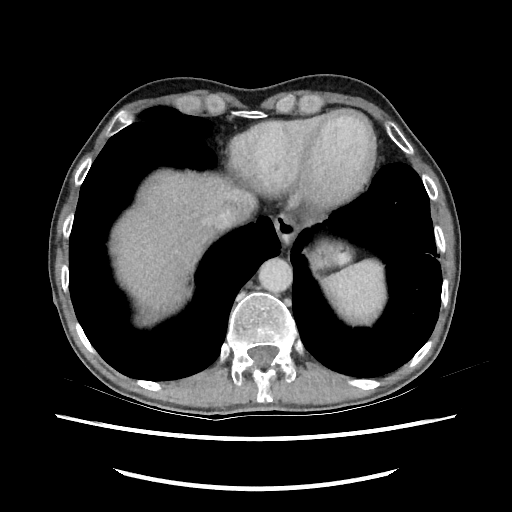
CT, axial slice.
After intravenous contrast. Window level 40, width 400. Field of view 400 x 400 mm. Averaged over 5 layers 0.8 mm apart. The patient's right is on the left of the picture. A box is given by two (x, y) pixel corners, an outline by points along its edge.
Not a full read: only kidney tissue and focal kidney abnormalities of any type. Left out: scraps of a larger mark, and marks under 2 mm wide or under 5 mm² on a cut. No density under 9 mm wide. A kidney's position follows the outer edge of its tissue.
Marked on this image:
No kidney is on this slice, which lies less than 3 cm above the level of the kidneys.